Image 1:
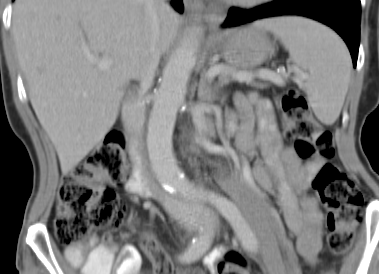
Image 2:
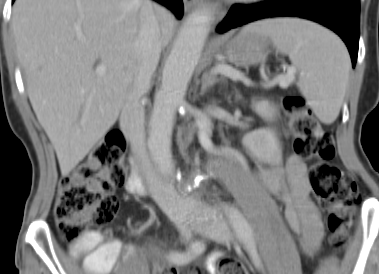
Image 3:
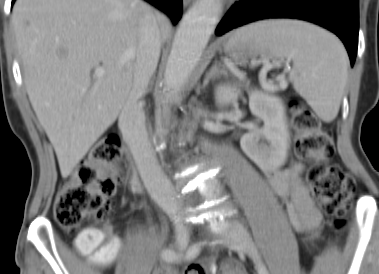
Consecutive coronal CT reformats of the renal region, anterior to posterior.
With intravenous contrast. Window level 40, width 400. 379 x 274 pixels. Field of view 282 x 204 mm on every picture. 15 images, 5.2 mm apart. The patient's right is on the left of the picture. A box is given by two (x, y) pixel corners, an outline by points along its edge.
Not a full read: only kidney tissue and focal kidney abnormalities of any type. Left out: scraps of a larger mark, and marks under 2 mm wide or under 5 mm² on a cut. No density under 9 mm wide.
Left kidney: first seen on image 2. Images 1 to 3: no focal lesion recorded.
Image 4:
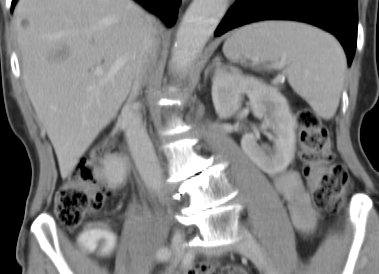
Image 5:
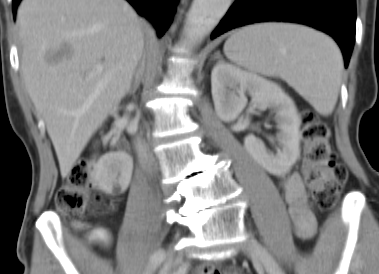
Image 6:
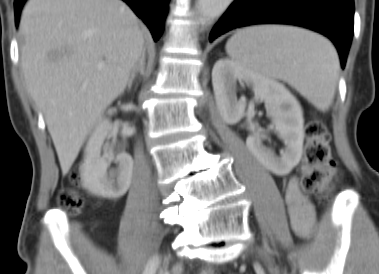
Right kidney: first seen on image 4. Image 5: right kidney (87, 149)-(135, 196) and left kidney (209, 60)-(303, 179). Focal lesion of the right kidney, anteromedial lower third, 8 x 7 mm, seen from image 5 to 6; on image 5 it is at (112, 183)-(123, 195).
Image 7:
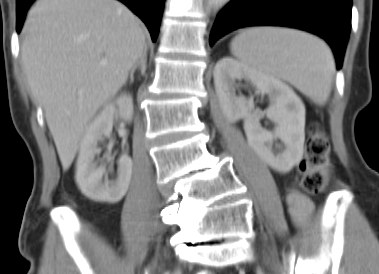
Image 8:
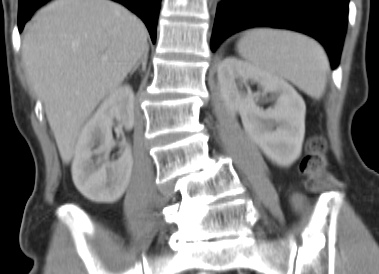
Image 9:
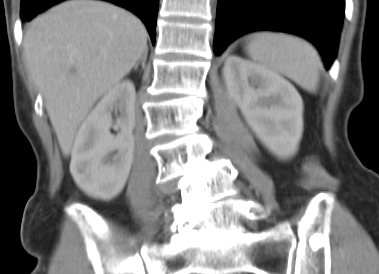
Image 9: right kidney (68, 77)-(138, 202) and left kidney (220, 52)-(305, 161). Focal lesion of the right kidney, lateral lower third, 5 x 4 mm, seen on image 9, (78, 168)-(84, 174).
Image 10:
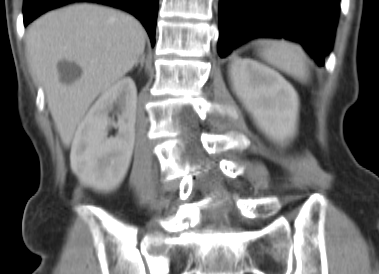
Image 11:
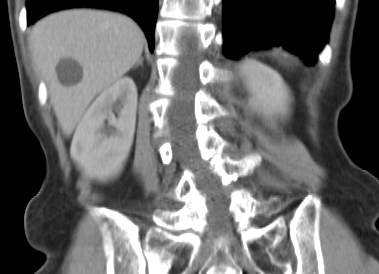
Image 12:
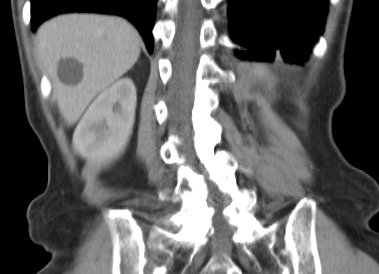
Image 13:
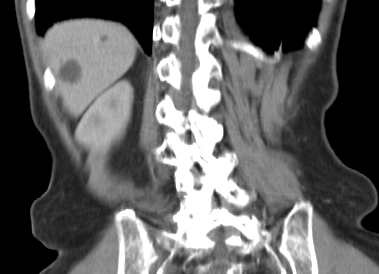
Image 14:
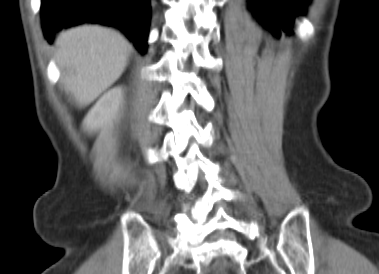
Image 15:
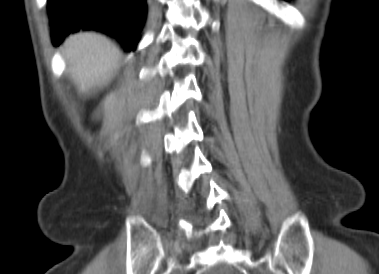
Image 10: right kidney (68, 75)-(139, 194) and left kidney (227, 55)-(302, 147). The left kidney ends on image 11. Right kidney: last seen on image 14.
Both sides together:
Right kidney: about 10 cm long, about 100 mL of kidney tissue, two marked focal lesions.
The left kidney measures about 10 cm from pole to pole (tissue volume about 120 mL), with no marked focal lesions.